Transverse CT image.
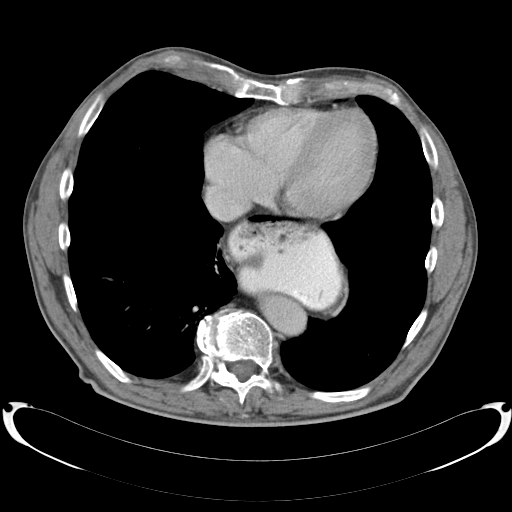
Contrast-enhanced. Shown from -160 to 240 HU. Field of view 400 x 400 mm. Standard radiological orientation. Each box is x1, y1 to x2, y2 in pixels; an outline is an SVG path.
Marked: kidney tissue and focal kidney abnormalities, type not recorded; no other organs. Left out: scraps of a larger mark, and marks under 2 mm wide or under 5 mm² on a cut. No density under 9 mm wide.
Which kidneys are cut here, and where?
The slice lies above the level of the kidneys, by less than 3 cm; no kidney tissue is cut.
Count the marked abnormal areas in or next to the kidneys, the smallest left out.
None.